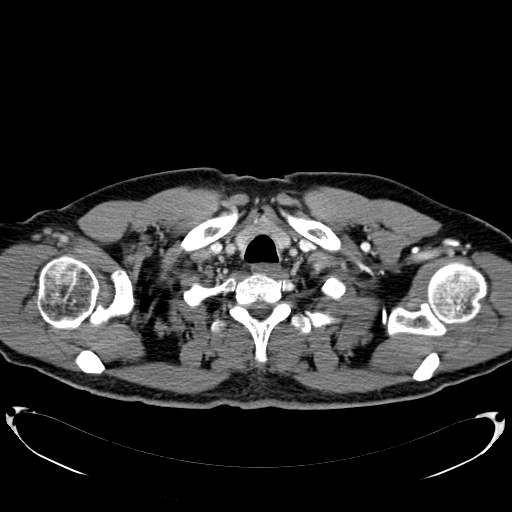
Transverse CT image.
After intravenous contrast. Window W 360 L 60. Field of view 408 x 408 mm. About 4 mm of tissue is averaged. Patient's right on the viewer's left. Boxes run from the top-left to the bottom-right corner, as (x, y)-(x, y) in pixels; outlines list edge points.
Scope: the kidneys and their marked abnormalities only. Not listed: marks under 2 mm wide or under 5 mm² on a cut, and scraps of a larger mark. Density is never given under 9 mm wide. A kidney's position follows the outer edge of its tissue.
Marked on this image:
This slice is roughly 30 cm above the level of the kidneys and shows no kidney.